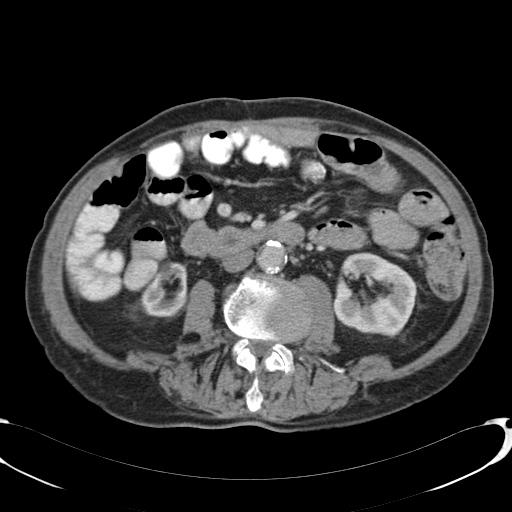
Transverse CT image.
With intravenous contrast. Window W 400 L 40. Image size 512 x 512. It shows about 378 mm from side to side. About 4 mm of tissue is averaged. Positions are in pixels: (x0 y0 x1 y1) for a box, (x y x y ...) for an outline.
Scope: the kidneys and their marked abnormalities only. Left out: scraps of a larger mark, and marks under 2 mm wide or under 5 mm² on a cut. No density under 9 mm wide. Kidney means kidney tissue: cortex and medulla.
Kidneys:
Right kidney tissue: outline (171 264 178 264 184 267 185 269 185 273 187 276 186 300 183 306 175 314 164 318 158 318 147 314 145 309 142 308 142 298 145 291 157 273 164 276 171 272), at the level of its lower pole. The left renal parenchyma is at (332 251 418 338).
[{"finding": "lesion", "kidney": "right", "notes": "seen only at its margin on this cut", "location": "(142 307 147 313)"},
{"finding": "lesion", "kidney": "right", "site": "anterior part", "size": "1.1 x 0.9 cm", "location": "(158 261 172 277)"}]
The left kidney shows no marked lesion here.